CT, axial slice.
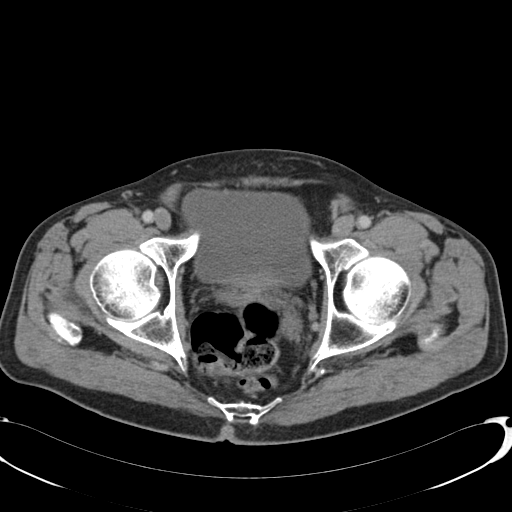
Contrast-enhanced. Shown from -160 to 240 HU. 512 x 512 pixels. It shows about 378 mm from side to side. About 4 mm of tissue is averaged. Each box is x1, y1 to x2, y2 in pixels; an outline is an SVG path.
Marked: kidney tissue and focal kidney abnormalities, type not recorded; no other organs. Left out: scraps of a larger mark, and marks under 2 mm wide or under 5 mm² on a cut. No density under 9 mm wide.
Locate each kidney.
This slice is about 13 cm below the level of the kidneys and shows no kidney.
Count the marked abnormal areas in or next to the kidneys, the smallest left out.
None.